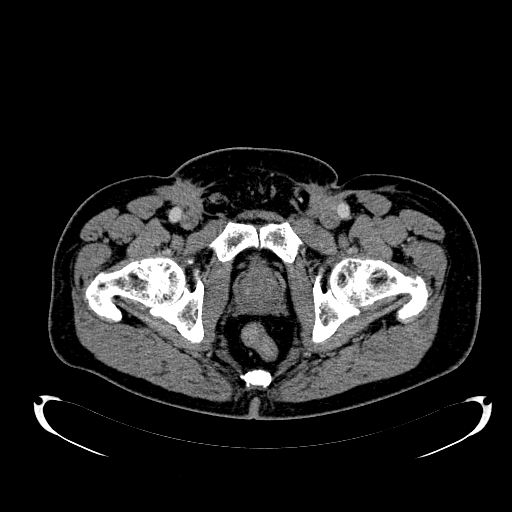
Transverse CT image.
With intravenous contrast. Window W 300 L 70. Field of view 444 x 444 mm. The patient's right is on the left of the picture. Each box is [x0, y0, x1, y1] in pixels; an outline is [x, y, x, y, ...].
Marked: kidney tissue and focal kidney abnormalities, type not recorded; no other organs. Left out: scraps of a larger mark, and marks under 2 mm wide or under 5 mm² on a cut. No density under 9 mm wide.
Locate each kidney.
No kidney is on this slice, which lies roughly 18 cm below the level of the kidneys.
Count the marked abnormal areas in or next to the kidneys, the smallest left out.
None.